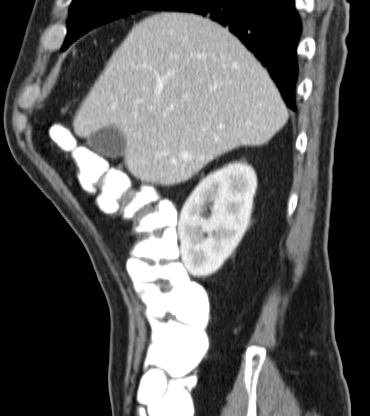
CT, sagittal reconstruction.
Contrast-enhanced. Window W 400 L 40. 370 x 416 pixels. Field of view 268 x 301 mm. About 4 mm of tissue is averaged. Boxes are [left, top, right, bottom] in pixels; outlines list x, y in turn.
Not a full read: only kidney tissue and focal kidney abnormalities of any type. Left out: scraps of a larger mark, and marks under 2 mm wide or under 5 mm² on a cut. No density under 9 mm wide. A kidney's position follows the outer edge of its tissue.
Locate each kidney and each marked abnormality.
Right kidney tissue: [175, 160, 258, 279].
No lesion is recorded in the right kidney on this cut.